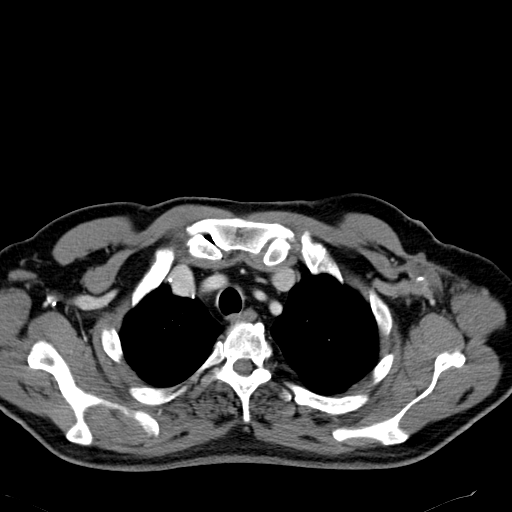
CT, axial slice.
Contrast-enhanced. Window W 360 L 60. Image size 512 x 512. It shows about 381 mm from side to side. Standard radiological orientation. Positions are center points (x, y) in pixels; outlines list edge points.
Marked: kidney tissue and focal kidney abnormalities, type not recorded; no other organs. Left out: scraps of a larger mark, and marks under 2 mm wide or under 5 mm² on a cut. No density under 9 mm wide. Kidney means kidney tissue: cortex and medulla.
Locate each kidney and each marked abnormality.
The slice lies above the level of the kidneys, by roughly 22 cm; no kidney tissue is cut.